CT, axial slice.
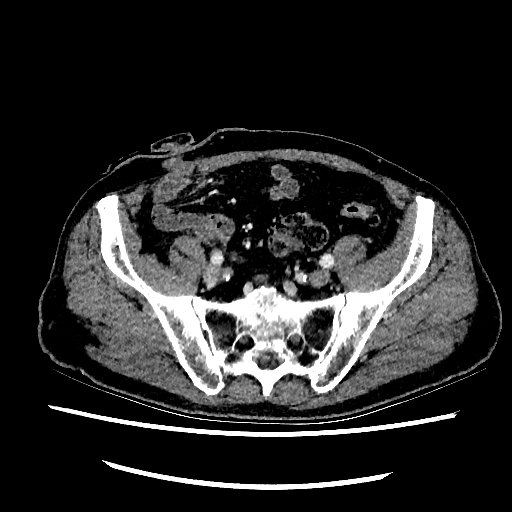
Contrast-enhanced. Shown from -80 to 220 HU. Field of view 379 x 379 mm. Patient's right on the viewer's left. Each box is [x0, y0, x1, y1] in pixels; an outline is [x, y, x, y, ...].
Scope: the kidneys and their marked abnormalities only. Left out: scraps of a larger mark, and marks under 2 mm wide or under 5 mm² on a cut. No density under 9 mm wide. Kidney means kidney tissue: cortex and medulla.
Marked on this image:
The slice lies below the level of the kidneys, by roughly 10 cm; no kidney tissue is cut.